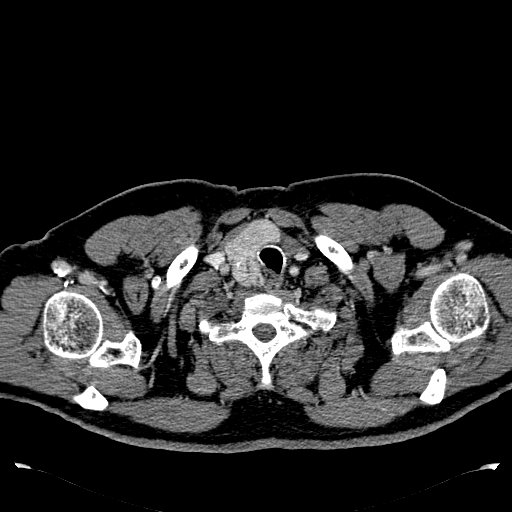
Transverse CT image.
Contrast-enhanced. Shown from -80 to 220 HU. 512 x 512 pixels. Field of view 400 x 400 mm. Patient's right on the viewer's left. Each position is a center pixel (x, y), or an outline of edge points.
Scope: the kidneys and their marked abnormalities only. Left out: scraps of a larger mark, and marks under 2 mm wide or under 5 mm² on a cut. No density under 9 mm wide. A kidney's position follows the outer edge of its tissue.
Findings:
The slice lies above the level of the kidneys, by about 28 cm; no kidney tissue is cut.